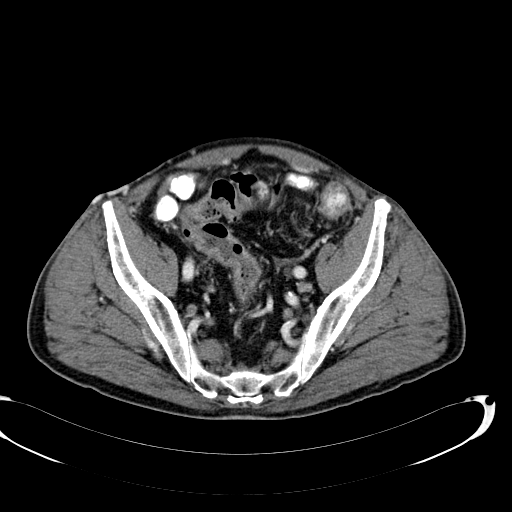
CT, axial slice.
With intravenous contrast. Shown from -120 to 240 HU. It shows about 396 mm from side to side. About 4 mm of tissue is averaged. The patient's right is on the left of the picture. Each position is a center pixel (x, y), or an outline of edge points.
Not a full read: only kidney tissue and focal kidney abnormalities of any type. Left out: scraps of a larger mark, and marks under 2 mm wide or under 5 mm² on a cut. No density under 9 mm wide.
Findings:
The slice lies below the level of the kidney, by roughly 10 cm; no kidney tissue is cut.